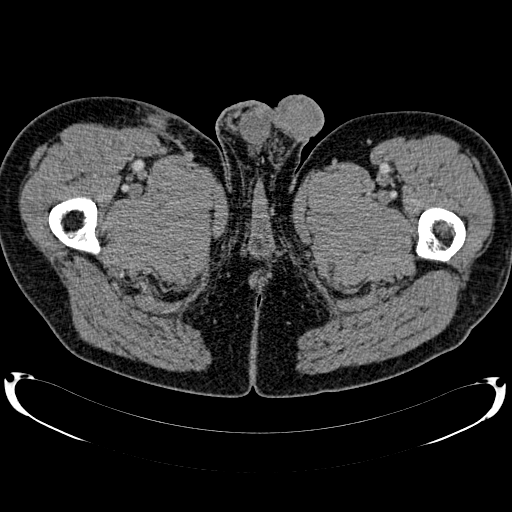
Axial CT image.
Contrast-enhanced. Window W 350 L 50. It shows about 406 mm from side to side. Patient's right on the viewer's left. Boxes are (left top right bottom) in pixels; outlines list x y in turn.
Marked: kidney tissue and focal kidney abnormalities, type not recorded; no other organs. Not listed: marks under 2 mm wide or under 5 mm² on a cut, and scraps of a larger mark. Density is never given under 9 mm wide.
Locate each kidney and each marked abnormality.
No kidney is on this slice, which lies about 27 cm below the level of the kidneys.